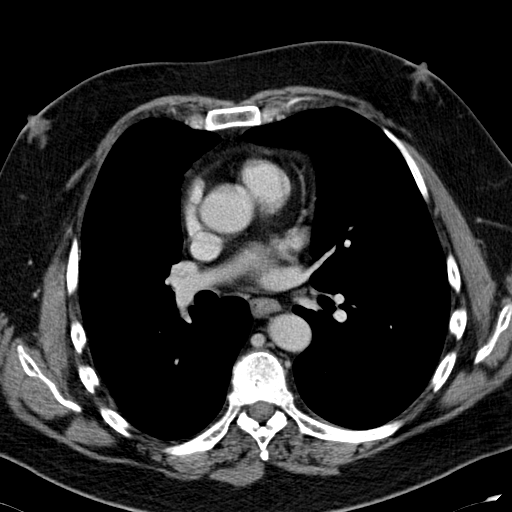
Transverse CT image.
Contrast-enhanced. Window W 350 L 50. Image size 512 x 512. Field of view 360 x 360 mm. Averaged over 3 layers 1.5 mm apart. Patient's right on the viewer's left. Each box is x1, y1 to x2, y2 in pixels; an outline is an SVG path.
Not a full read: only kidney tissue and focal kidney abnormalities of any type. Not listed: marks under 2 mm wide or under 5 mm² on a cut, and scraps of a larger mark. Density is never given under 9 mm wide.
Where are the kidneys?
No kidney is on this slice, which lies about 14 cm above the level of the kidneys.
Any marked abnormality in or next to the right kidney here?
No.
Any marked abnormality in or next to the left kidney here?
No.